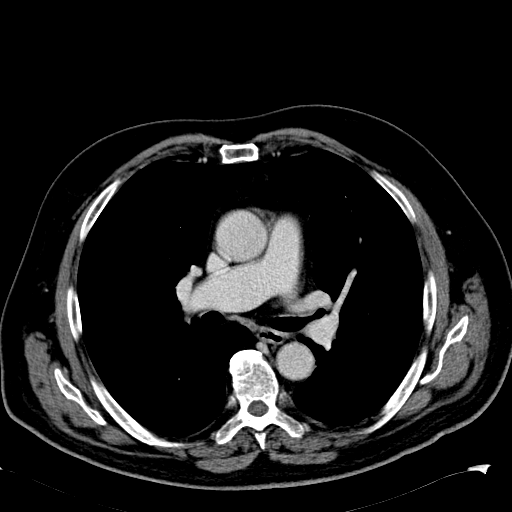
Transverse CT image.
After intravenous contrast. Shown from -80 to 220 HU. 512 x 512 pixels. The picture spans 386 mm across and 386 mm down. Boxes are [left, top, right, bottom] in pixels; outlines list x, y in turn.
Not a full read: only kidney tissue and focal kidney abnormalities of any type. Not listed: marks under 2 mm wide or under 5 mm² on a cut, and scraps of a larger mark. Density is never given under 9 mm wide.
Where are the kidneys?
No kidney is on this slice, which lies about 18 cm above the level of the kidney.
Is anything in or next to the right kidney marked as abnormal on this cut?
No.
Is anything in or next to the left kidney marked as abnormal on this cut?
No.